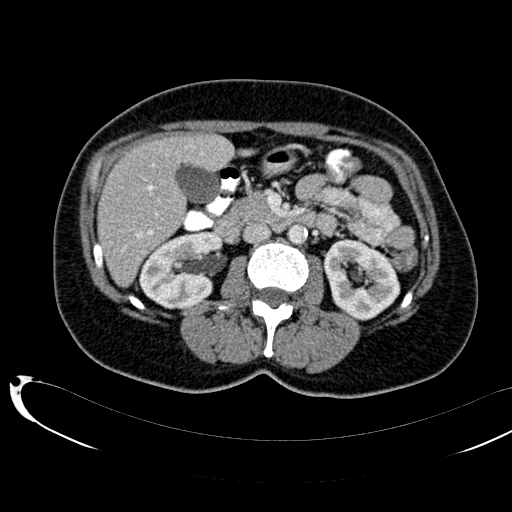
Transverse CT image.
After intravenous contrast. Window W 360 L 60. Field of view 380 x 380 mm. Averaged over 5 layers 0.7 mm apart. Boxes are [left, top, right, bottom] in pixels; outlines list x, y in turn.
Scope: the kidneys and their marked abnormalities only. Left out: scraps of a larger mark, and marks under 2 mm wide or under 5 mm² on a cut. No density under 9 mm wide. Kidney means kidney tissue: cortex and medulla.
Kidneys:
Right kidney tissue: outline [197, 233, 214, 234, 222, 240, 222, 246, 219, 249, 207, 252, 205, 251, 194, 256, 183, 258, 181, 266, 173, 266, 171, 268, 171, 272, 174, 275, 201, 275, 211, 281, 212, 289, 209, 294, 203, 299, 189, 307, 170, 308, 162, 306, 152, 298, 148, 297, 142, 289, 140, 284, 142, 268, 147, 259, 163, 245, 176, 238], cut through its middle third. Left kidney tissue: outline [345, 240, 357, 241, 362, 244, 365, 244, 368, 248, 373, 249, 375, 252, 378, 252, 388, 261, 389, 264, 395, 270, 395, 273, 397, 275, 397, 280, 400, 284, 399, 294, 394, 302, 376, 317, 370, 319, 359, 319, 351, 315, 338, 305, 333, 298, 326, 274, 325, 258, 326, 254, 336, 242].
No focal abnormality is marked in either kidney on this image.